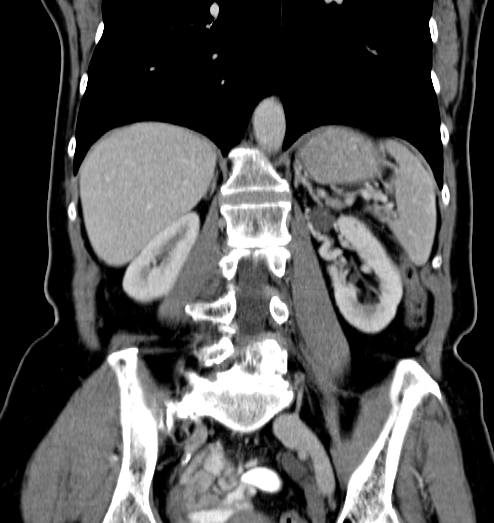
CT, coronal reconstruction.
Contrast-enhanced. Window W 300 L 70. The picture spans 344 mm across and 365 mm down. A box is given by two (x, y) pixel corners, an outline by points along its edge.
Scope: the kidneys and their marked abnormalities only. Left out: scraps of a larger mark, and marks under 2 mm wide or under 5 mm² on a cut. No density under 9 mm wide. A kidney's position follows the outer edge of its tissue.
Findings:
Right kidney tissue: (121, 211)-(201, 304). Left kidney (327, 216)-(404, 336).
The right kidney shows no marked abnormality here.